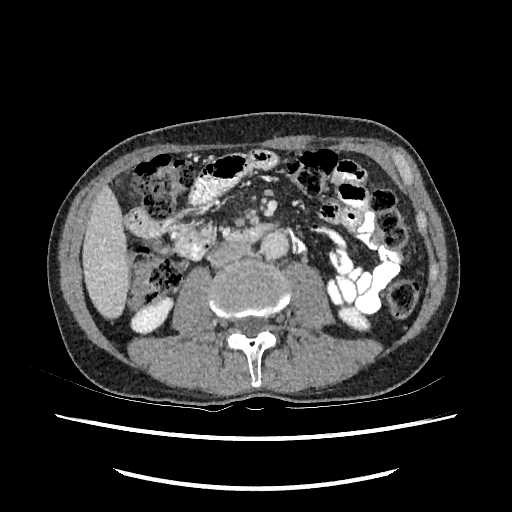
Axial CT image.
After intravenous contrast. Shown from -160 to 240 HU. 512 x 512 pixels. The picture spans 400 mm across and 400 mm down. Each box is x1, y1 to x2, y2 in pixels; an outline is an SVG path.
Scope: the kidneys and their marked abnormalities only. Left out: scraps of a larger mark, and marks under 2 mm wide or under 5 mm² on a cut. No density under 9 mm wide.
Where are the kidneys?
Right kidney x1=131 y1=297 x2=175 y2=334, at the level of its lower pole. Left kidney x1=339 y1=307 x2=371 y2=332; the slice crosses its lower pole.
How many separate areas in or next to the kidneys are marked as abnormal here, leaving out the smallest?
None.
No focal abnormality is marked in either kidney on this image.